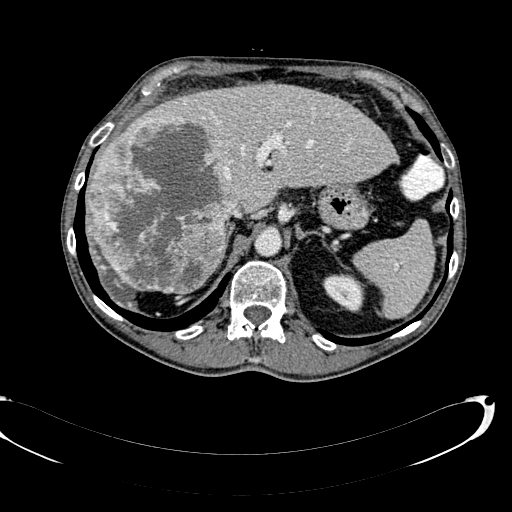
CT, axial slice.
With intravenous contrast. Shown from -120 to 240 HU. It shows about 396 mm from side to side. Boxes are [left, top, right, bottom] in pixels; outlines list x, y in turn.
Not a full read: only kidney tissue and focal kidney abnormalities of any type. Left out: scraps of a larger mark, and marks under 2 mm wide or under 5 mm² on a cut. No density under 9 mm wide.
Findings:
The right kidney is not seen on this cut. Left kidney [321, 272, 365, 315], at the level of its upper pole.
No focal abnormality is marked in the left kidney on this image.